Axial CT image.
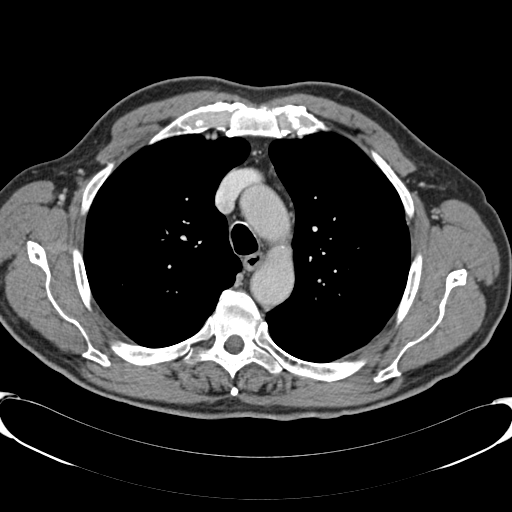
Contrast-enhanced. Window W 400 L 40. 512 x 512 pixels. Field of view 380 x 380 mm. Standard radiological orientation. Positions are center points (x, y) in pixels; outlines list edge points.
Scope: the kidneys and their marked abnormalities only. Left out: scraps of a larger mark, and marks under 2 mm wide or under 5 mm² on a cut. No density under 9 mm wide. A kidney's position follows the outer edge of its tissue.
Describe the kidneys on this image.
The slice lies above the level of the kidneys, by about 21 cm; no kidney tissue is cut.